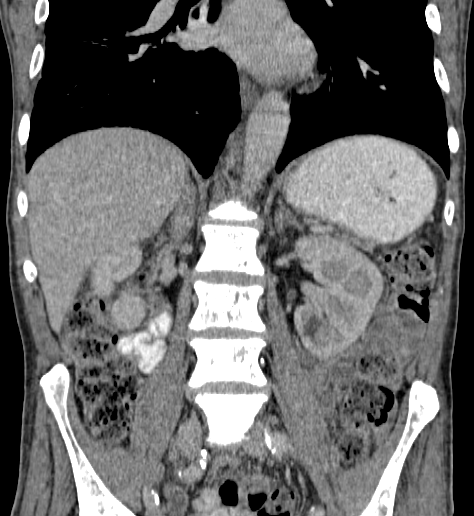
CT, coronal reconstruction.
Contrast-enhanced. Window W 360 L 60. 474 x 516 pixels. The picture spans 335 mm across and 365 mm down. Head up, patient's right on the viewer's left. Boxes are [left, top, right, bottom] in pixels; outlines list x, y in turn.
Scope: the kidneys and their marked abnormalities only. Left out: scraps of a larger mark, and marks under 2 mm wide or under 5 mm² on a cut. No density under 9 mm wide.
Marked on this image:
Right kidney tissue: in two parts, outline [108, 246, 131, 246, 133, 248, 140, 248, 142, 256, 139, 262, 139, 267, 126, 280, 119, 280, 115, 282, 113, 284, 115, 288, 103, 295, 100, 291, 95, 290, 94, 274, 96, 272, 96, 265, 100, 258, 100, 255, 103, 250, 107, 249] and outline [123, 295, 140, 295, 141, 298, 148, 304, 140, 324, 132, 329, 119, 329, 114, 324, 114, 306, 116, 304, 116, 300, 119, 299]. Left kidney [292, 233, 385, 358].
[{"finding": "focal abnormality", "kidney": "left", "site": "medial lower pole", "size": "16 by 12 mm", "density": "attenuation near 0 HU, close to water in density, darker than the nearby kidney tissue (about 75 HU)", "location": "[303, 314, 323, 338]"}]
No focal abnormality is marked in the right kidney on this image.